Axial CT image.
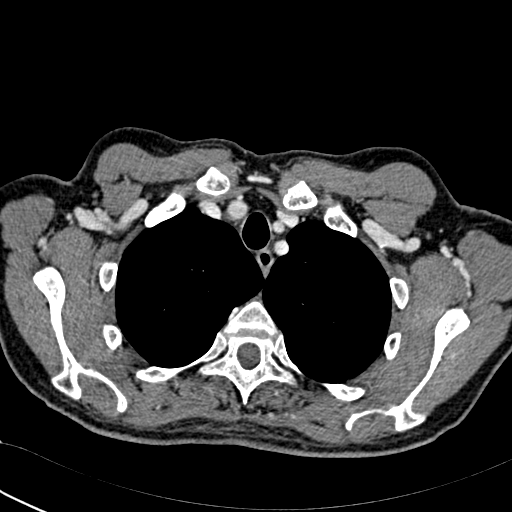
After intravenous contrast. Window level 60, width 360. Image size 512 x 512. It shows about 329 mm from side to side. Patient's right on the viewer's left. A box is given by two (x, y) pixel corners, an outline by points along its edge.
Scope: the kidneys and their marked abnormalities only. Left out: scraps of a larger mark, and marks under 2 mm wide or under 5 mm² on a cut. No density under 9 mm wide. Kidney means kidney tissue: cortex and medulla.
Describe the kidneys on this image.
The slice lies above the level of the kidney, by about 24 cm; no kidney tissue is cut.